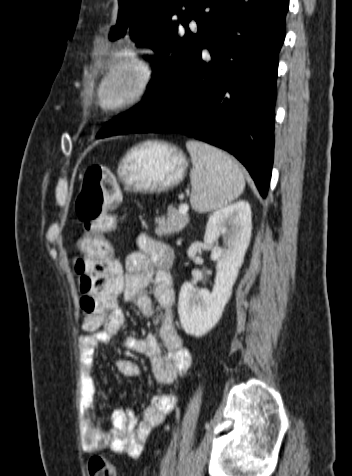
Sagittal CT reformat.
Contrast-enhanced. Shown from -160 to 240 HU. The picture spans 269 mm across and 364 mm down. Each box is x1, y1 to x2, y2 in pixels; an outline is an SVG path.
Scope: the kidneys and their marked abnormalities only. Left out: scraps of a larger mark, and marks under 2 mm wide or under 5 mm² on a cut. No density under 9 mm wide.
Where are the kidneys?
Left kidney x1=176 y1=200 x2=254 y2=339.
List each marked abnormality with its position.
The left kidney shows no marked lesion here.